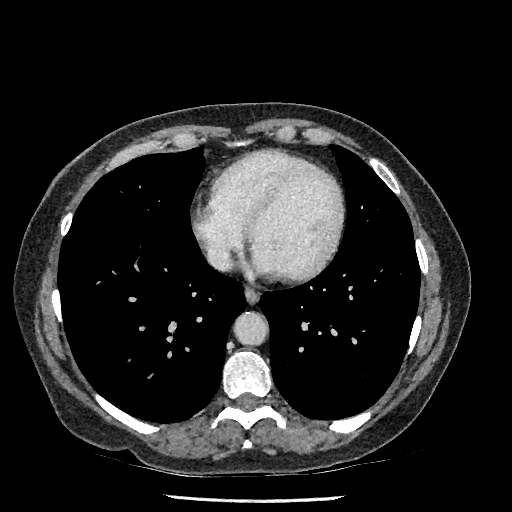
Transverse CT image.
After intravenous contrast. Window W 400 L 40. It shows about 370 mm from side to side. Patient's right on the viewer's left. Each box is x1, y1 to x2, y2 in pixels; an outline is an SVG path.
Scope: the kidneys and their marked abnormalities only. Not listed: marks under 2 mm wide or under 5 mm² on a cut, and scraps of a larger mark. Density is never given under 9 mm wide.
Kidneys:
This slice is about 9 cm above the level of the kidneys and shows no kidney.